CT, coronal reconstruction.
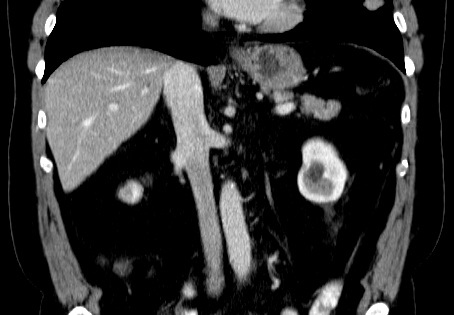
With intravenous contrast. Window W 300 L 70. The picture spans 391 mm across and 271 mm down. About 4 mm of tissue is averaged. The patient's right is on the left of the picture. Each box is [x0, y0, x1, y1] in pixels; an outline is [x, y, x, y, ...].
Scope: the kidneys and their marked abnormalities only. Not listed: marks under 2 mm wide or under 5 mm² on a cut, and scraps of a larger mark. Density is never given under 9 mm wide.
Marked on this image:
No right kidney on this image. The left renal parenchyma is at [296, 136, 349, 206].
Abnormality of the left kidney, 15 mm, at [307, 161, 324, 179]; average density 20 HU, hypodense to the adjacent parenchyma (135 HU).